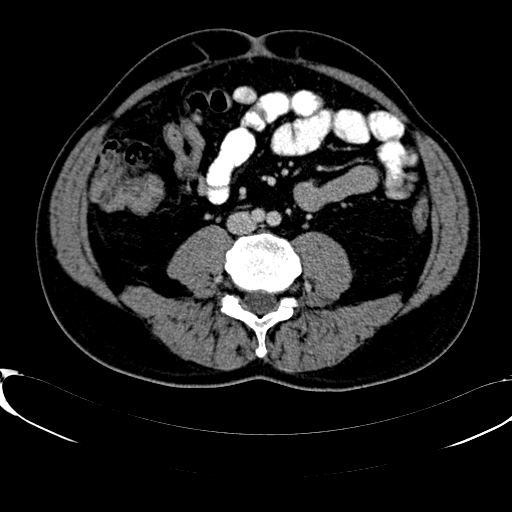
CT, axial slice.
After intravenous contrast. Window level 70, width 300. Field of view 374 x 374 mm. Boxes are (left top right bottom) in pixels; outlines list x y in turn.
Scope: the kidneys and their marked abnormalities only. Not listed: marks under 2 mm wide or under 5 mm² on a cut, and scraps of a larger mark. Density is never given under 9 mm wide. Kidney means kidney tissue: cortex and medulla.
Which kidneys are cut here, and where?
This slice is about 3 cm below the level of the kidneys and shows no kidney.
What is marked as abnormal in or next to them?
None.